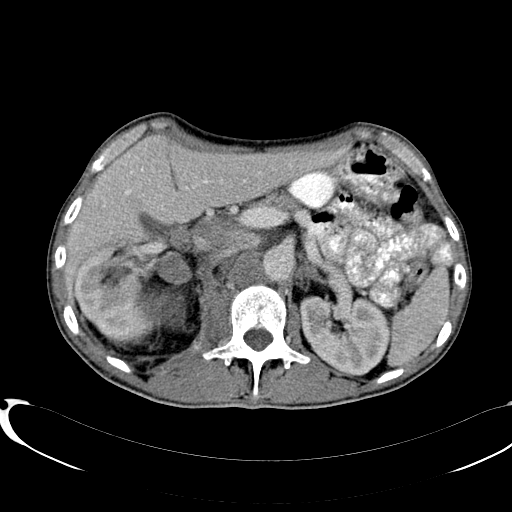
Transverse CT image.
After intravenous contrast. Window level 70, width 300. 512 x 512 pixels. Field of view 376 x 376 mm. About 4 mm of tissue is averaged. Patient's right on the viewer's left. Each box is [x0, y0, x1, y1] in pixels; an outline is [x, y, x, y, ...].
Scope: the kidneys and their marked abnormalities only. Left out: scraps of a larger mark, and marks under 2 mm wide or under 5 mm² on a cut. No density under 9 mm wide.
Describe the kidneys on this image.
Right kidney tissue: in two parts, outline [112, 241, 127, 242, 127, 245, 118, 246, 114, 250, 111, 254, 113, 257, 128, 257, 135, 259, 133, 261, 134, 261, 139, 261, 140, 293, 133, 303, 143, 314, 149, 325, 148, 332, 143, 336, 142, 339, 139, 340, 130, 340, 129, 342, 123, 342, 122, 340, 113, 339, 111, 336, 106, 335, 99, 328, 99, 326, 87, 316, 87, 314, 80, 306, 79, 302, 74, 297, 74, 289, 76, 278, 78, 277, 78, 271, 80, 267, 83, 265, 84, 261, 88, 259, 94, 252, 101, 249, 103, 246, 111, 244] and [116, 243, 141, 258]. Left kidney tissue: outline [311, 297, 322, 299, 329, 304, 329, 317, 327, 319, 328, 328, 336, 336, 343, 341, 350, 336, 349, 313, 350, 308, 354, 302, 358, 300, 364, 300, 370, 302, 379, 308, 384, 314, 388, 324, 388, 343, 385, 354, 380, 362, 363, 375, 348, 375, 348, 373, 340, 372, 324, 362, 311, 348, 302, 328, 302, 314, 300, 314, 300, 305, 301, 306, 306, 299].
No focal abnormality is marked in the left kidney on this image.